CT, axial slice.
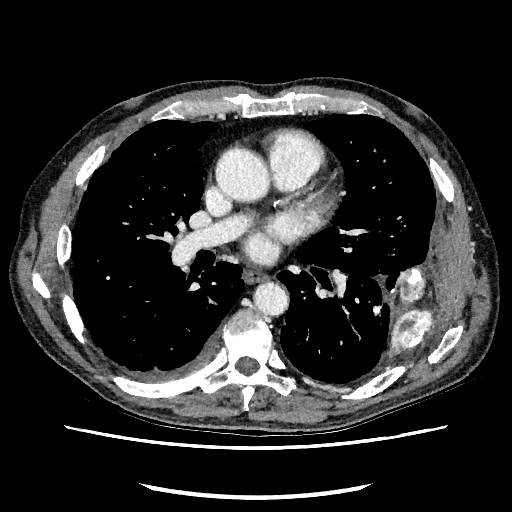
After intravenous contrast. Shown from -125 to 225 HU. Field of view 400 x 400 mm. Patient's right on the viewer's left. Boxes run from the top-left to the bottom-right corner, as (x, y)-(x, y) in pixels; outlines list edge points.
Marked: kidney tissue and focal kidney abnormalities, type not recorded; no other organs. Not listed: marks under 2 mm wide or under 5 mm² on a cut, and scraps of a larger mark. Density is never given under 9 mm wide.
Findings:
No kidney is on this slice, which lies roughly 11 cm above the level of the kidneys.